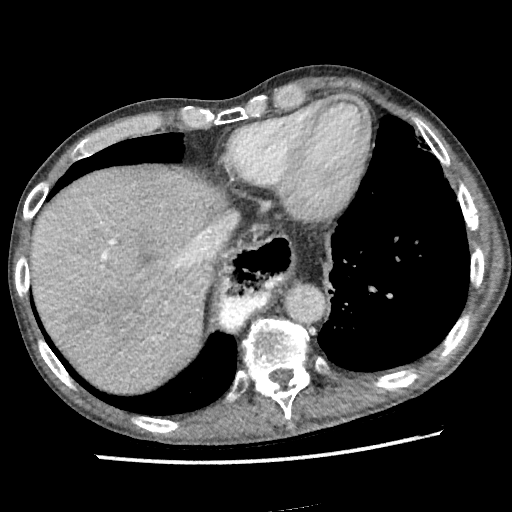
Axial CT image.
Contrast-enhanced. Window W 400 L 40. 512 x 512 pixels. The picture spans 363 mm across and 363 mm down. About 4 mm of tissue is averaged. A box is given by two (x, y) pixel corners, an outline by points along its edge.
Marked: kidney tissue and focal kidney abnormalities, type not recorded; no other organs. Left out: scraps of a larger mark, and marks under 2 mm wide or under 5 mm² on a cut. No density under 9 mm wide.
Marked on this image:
The slice lies above the level of the kidneys, by less than 3 cm; no kidney tissue is cut.